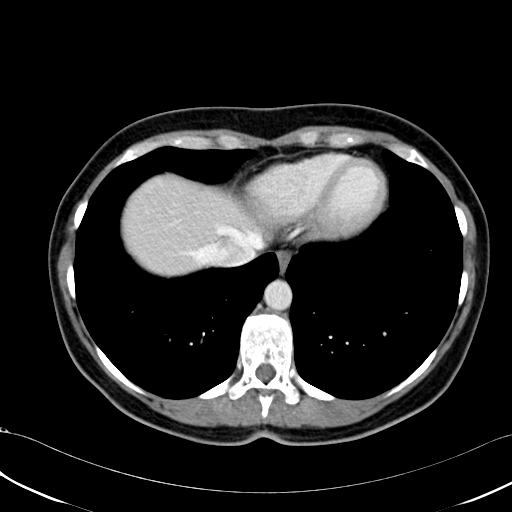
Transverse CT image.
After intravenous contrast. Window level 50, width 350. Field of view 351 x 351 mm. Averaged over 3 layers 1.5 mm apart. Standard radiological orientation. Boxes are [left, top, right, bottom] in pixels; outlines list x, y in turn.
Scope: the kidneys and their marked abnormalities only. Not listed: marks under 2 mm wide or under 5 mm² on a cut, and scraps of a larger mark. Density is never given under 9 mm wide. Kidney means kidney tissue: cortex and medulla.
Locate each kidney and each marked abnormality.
No kidney is on this slice, which lies roughly 3 cm above the level of the kidneys.